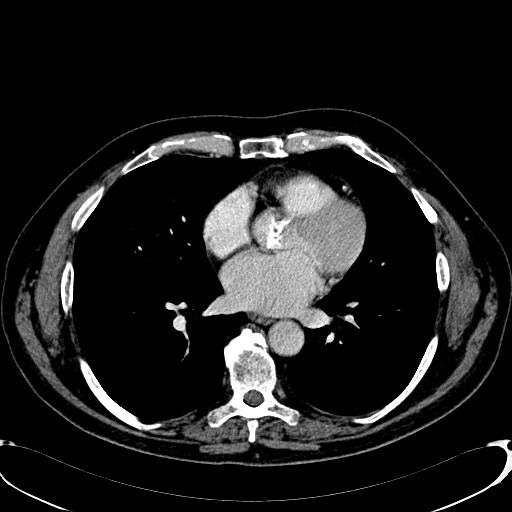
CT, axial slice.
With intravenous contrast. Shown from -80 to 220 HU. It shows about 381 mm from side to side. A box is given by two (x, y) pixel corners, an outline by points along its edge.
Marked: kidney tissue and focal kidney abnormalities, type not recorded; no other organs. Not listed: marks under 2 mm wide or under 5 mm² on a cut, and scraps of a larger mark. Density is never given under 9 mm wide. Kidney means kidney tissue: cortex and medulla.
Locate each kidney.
No kidney is on this slice, which lies about 14 cm above the level of the kidneys.
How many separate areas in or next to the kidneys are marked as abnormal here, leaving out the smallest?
None.